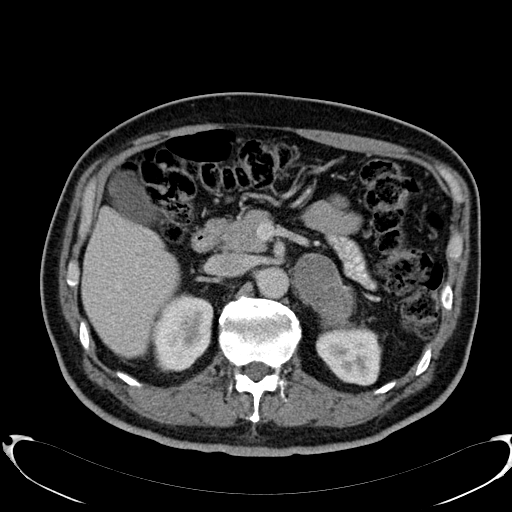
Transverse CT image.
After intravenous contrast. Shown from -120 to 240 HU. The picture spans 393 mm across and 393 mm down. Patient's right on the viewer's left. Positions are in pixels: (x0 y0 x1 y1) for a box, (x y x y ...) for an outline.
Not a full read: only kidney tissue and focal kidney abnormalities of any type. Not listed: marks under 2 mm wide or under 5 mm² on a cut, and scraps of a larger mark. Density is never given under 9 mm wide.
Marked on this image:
Right kidney tissue: (152 294 215 372); the slice crosses its upper third. Left kidney tissue: (315 328 382 388); the slice crosses its upper third.
No focal abnormality is marked in either kidney on this image.